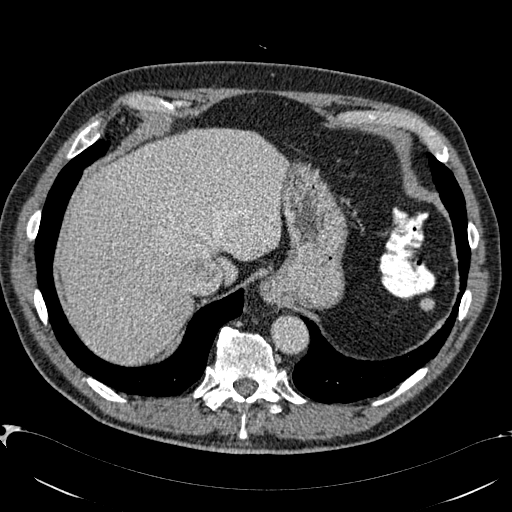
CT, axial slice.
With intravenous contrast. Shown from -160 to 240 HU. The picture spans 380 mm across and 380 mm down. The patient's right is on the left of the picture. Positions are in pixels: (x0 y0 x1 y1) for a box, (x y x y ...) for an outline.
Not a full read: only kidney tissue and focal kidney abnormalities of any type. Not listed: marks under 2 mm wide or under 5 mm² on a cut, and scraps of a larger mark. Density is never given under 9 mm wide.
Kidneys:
This slice is roughly 4 cm above the level of the kidney and shows no kidney.